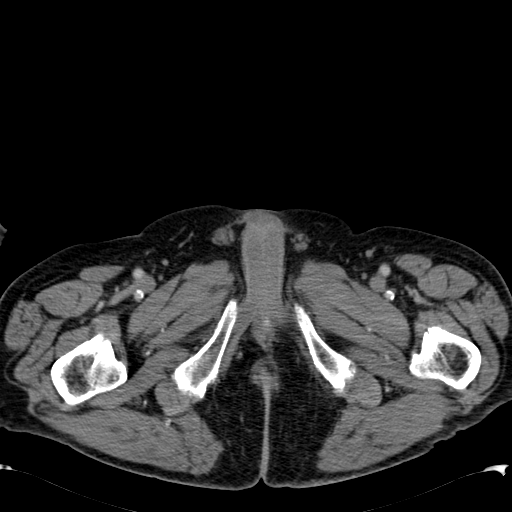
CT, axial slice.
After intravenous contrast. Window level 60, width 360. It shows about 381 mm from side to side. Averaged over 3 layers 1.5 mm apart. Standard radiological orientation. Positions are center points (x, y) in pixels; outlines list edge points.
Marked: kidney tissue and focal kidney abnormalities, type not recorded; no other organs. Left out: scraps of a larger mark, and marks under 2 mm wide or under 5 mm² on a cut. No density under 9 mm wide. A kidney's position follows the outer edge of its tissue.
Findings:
The slice lies below the level of the kidneys, by about 25 cm; no kidney tissue is cut.